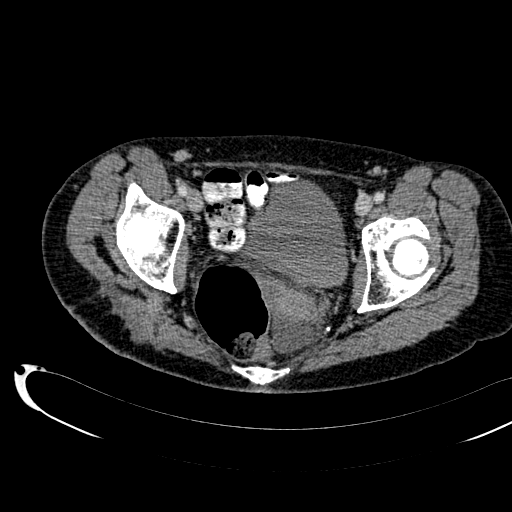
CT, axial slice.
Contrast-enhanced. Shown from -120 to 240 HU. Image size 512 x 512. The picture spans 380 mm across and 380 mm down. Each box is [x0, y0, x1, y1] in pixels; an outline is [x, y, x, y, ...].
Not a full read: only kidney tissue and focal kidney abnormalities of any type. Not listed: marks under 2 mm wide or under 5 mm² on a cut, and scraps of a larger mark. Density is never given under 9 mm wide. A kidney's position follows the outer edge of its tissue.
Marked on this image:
This slice is about 18 cm below the level of the kidneys and shows no kidney.